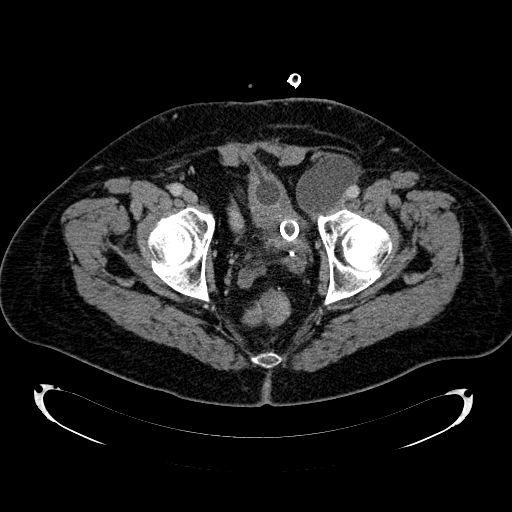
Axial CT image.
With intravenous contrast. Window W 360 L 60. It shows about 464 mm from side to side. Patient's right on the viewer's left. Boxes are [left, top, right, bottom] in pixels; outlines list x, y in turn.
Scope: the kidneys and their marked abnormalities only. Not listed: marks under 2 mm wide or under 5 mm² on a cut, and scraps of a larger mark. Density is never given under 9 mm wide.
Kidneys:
No kidney is on this slice, which lies roughly 18 cm below the level of the kidneys.